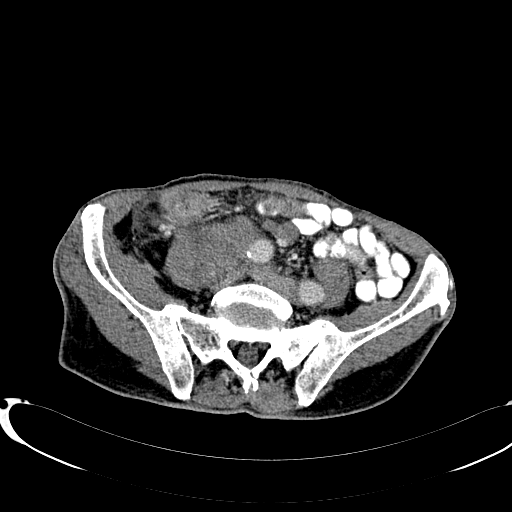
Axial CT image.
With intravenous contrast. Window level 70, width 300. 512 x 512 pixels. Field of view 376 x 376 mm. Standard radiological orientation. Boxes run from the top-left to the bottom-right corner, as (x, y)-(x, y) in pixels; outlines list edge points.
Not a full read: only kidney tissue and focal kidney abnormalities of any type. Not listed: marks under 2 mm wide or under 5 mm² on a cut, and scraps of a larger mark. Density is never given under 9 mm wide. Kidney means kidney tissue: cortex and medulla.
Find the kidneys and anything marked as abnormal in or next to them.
This slice is about 8 cm below the level of the kidneys and shows no kidney.